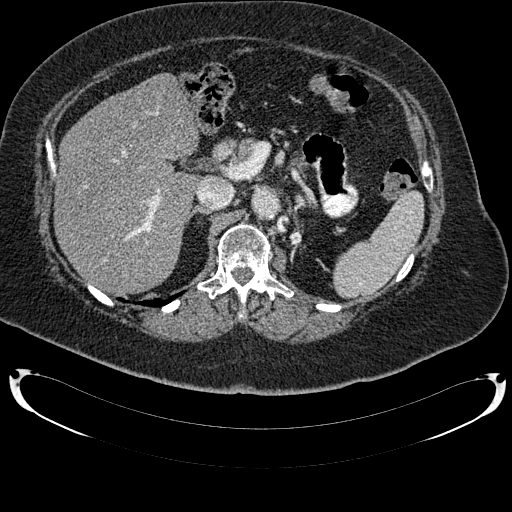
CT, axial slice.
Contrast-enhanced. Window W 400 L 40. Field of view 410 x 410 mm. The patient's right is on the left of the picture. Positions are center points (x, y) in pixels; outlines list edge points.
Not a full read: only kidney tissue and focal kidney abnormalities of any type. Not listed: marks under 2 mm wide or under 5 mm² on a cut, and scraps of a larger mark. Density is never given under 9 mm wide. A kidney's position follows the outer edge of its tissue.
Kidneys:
The slice lies above the level of the kidney, by less than 3 cm; no kidney tissue is cut.